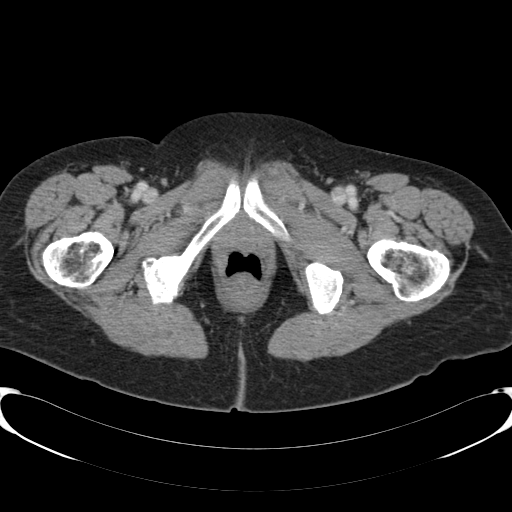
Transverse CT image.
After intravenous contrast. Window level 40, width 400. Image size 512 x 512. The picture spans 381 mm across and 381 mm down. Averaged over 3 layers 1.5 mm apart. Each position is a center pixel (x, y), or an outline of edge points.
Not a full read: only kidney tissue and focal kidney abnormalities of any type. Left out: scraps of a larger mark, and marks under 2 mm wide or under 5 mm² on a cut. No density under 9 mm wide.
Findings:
This slice is about 18 cm below the level of the kidneys and shows no kidney.